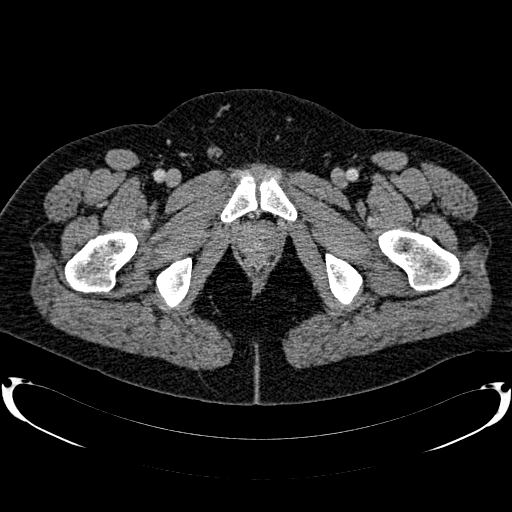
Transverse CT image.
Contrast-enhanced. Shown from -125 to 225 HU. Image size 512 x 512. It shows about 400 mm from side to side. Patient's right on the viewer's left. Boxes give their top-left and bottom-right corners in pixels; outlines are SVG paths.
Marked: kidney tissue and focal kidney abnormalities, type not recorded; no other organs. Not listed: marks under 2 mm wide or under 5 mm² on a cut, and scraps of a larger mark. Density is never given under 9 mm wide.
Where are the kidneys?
This slice is about 22 cm below the level of the kidneys and shows no kidney.
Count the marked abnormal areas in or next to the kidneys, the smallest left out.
None.